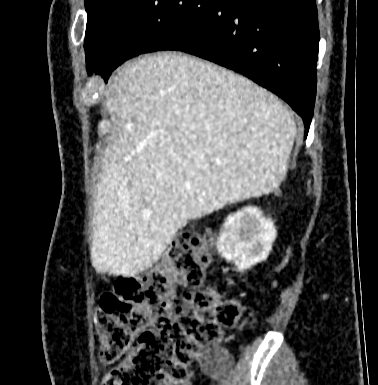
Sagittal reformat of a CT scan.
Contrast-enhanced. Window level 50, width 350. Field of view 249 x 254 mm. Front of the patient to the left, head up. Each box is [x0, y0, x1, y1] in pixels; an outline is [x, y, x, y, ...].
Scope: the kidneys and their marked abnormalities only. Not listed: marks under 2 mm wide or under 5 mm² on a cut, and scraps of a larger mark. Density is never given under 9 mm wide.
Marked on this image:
Right kidney tissue: outline [242, 208, 257, 208, 261, 210, 270, 220, 274, 222, 276, 228, 276, 237, 273, 241, 271, 251, 266, 259, 251, 266, 250, 268, 237, 269, 232, 260, 227, 259, 223, 256, 220, 248, 215, 241, 215, 236, 223, 230, 224, 222, 227, 217, 233, 214, 236, 210].
No focal lesion is recorded in the right kidney on this cut.